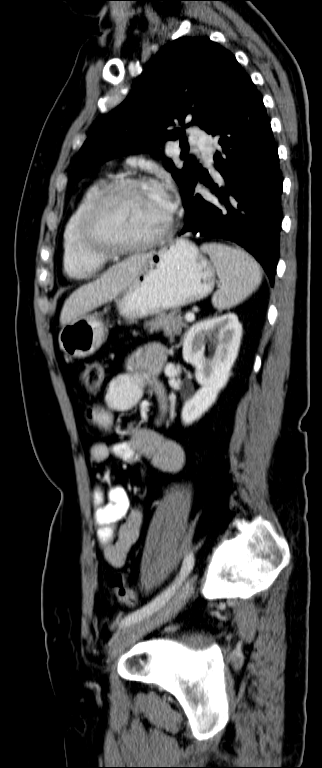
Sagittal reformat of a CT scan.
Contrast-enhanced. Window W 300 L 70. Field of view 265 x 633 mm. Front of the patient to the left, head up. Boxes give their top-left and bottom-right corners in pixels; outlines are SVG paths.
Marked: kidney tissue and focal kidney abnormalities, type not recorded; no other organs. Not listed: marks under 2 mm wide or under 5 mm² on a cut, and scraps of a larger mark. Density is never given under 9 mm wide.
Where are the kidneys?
Left kidney x1=180 y1=310 x2=244 y2=427.
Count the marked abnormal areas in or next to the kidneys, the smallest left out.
None.
The left kidney shows no marked focal lesion here.